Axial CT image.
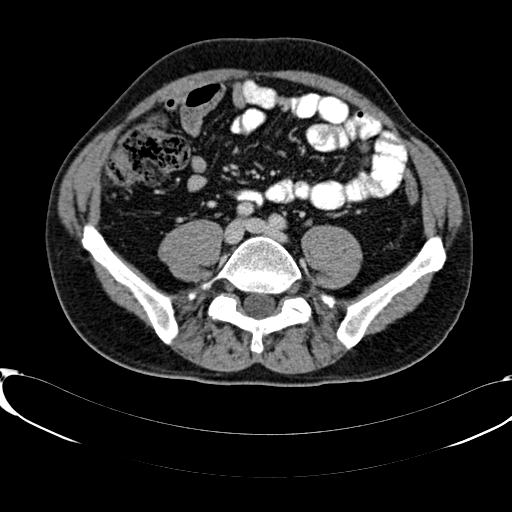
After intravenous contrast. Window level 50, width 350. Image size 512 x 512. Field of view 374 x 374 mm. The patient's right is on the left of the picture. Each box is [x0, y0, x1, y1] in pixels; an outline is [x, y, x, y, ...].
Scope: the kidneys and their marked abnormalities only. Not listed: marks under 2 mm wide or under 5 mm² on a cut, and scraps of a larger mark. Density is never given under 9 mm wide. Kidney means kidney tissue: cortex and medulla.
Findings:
This slice is about 5 cm below the level of the kidneys and shows no kidney.